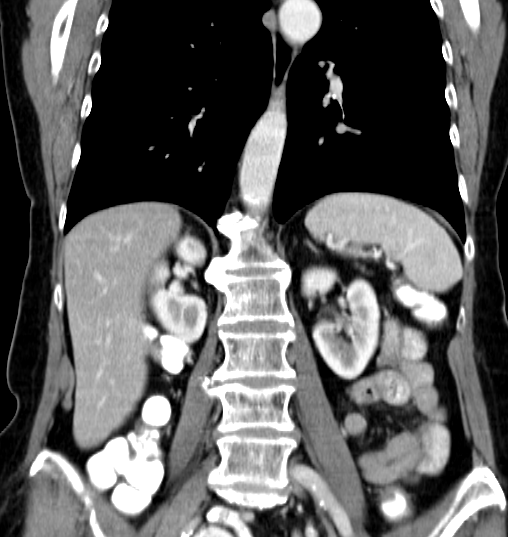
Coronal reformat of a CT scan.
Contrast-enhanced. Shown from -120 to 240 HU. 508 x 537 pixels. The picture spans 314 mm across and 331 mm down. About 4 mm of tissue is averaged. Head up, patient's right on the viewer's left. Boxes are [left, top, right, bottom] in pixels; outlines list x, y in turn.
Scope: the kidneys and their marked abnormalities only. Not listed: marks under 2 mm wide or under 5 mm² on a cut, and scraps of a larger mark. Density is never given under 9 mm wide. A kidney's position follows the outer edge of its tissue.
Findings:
Right kidney tissue: in two parts, outline [161, 265, 165, 265, 168, 269, 168, 278, 164, 285, 168, 291, 180, 291, 187, 296, 193, 296, 201, 299, 207, 308, 207, 321, 202, 335, 197, 341, 192, 343, 182, 341, 162, 324, 155, 311, 153, 299, 156, 291, 156, 271, 160, 268] and outline [187, 238, 192, 238, 196, 241, 198, 241, 204, 251, 203, 262, 199, 265, 187, 266, 177, 254, 178, 245, 183, 240, 185, 240]. Left kidney tissue: in two parts, outline [314, 269, 329, 270, 335, 274, 336, 279, 335, 283, 330, 291, 326, 294, 316, 295, 313, 298, 308, 298, 303, 294, 302, 280, 307, 271] and outline [357, 280, 363, 280, 370, 285, 375, 293, 380, 314, 378, 325, 378, 340, 374, 352, 362, 373, 355, 379, 341, 379, 323, 359, 315, 344, 312, 331, 317, 321, 342, 321, 343, 336, 346, 340, 349, 337, 351, 328, 351, 310, 346, 298, 346, 290, 353, 282].
No focal lesion is recorded in either kidney on this cut.